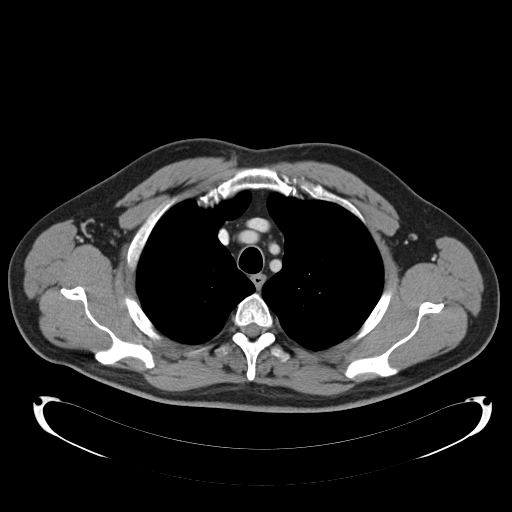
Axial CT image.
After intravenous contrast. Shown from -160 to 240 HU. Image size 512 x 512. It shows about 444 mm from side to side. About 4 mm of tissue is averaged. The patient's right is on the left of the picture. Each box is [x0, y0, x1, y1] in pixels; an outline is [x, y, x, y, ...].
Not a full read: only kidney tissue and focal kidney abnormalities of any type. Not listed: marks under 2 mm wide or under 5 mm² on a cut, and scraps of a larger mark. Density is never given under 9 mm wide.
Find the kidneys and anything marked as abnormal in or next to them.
This slice is roughly 24 cm above the level of the kidneys and shows no kidney.